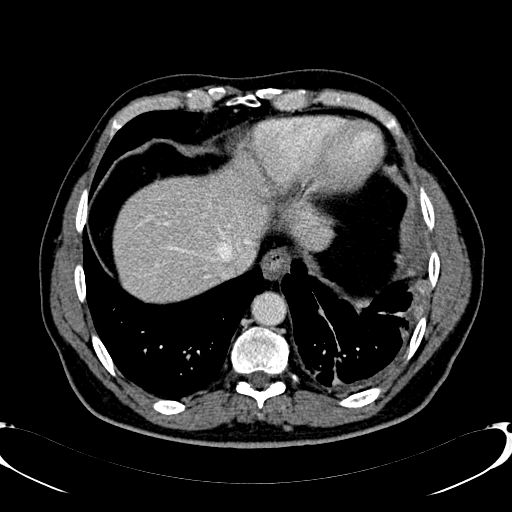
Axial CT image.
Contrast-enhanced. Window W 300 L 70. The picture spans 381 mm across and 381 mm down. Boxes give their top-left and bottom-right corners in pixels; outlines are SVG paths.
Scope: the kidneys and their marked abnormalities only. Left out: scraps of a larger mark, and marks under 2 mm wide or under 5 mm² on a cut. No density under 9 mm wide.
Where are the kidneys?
No kidney is on this slice, which lies roughly 7 cm above the level of the kidneys.
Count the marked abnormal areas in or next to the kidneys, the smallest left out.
None.